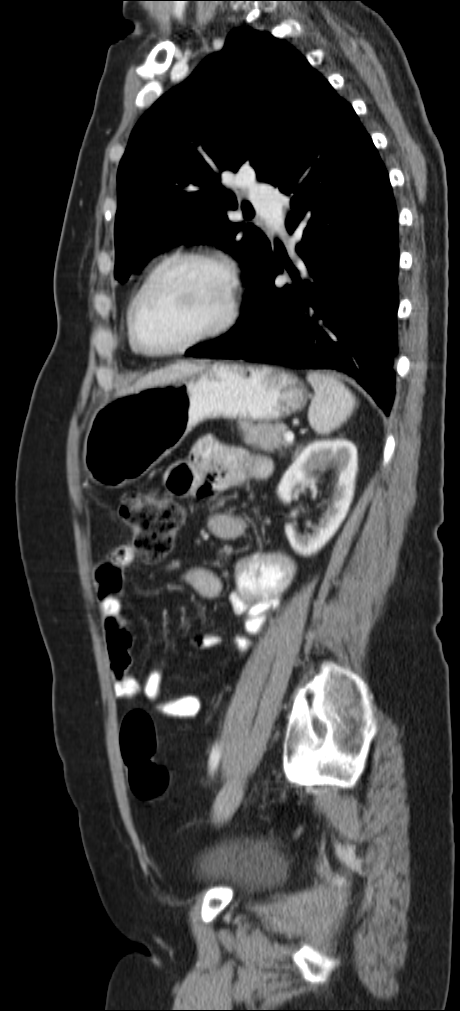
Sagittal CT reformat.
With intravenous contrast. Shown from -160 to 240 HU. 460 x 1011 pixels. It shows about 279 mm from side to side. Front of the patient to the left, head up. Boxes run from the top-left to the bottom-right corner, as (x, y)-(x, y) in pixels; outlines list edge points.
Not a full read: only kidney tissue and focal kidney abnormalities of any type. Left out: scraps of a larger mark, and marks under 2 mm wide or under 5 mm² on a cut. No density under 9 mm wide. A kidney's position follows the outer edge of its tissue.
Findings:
The left renal parenchyma is at (276, 436)-(360, 559).
No focal abnormality is marked in the left kidney on this image.